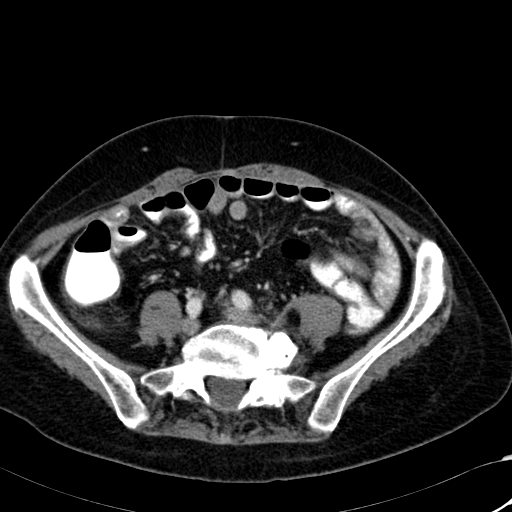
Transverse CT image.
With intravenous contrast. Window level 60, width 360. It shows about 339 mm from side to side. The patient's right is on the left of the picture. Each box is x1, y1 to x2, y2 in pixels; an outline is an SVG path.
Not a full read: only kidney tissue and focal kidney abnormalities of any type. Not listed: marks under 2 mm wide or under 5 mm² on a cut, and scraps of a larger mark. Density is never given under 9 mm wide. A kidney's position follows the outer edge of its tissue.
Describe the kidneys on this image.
No kidney is on this slice, which lies roughly 6 cm below the level of the kidney.